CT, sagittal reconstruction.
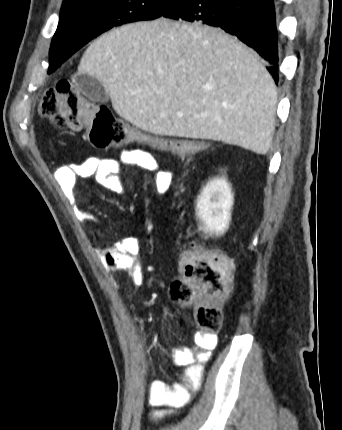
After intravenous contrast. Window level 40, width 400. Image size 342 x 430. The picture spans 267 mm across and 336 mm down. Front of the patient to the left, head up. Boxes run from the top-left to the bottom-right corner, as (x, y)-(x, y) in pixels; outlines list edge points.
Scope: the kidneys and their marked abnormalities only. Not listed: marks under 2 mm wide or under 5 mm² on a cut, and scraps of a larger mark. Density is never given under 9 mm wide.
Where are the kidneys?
Right kidney tissue: (193, 175)-(237, 238).
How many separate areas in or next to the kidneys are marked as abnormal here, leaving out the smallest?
None.
No focal lesion is recorded in the right kidney on this cut.